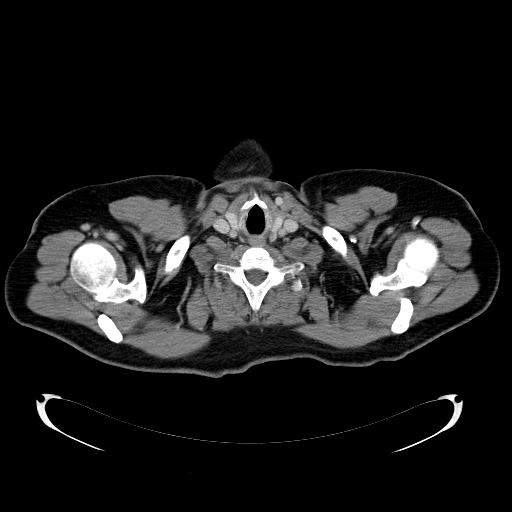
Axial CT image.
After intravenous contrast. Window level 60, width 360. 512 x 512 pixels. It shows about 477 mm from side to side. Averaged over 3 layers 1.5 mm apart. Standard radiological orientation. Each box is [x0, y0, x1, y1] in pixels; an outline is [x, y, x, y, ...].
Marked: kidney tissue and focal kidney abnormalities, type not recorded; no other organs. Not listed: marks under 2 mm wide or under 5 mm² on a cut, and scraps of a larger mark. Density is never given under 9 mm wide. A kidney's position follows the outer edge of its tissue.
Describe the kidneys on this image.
No kidney is on this slice, which lies about 27 cm above the level of the kidneys.